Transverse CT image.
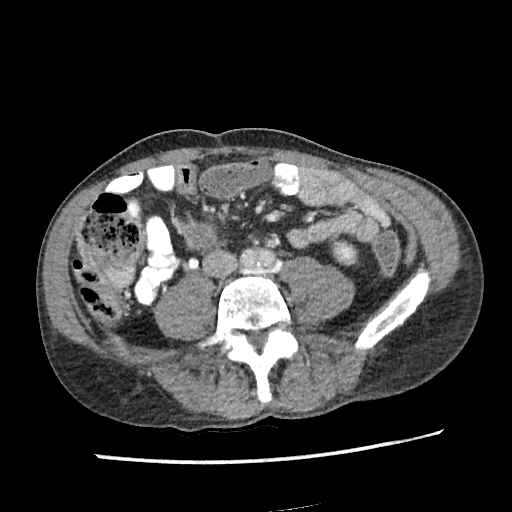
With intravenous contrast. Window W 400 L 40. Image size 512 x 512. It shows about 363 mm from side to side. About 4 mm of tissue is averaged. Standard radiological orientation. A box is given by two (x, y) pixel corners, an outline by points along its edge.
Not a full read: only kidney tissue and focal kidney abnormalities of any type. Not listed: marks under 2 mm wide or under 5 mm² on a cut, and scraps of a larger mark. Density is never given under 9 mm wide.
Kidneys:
The right kidney is not seen on this cut. Left kidney tissue: outline (336, 241) (343, 241) (344, 243) (353, 245) (358, 252) (357, 257) (358, 260) (355, 264) (351, 265) (341, 264) (340, 262) (337, 261) (337, 259) (333, 255) (333, 252) (331, 251) (331, 248) (333, 247) (333, 243) (335, 243), cut through its lower pole.
No focal abnormality is recorded in the left kidney on this cut.